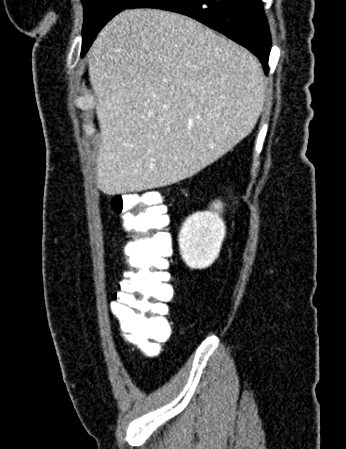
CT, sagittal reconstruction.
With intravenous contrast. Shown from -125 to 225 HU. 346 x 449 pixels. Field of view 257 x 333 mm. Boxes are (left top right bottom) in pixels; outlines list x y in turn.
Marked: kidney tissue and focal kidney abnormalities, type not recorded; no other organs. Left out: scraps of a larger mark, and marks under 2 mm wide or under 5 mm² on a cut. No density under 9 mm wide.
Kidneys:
Right kidney tissue: outline (216 200 223 200 224 204 227 206 226 209 222 209 219 211 219 213 225 218 225 221 227 223 227 235 223 240 220 254 216 261 209 268 201 270 188 270 182 262 178 247 176 245 177 234 184 225 186 219 189 217 191 212 201 210 207 206 212 206 215 204).
No focal abnormality is marked in the right kidney on this image.